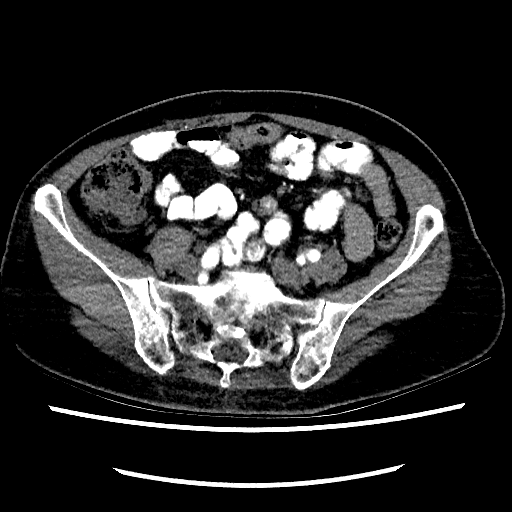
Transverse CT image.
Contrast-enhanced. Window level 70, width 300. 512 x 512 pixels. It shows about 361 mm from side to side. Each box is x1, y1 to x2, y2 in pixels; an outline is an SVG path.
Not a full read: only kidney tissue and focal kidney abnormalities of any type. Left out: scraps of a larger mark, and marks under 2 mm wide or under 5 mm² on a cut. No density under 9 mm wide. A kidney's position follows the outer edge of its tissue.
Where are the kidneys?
No kidney is on this slice, which lies about 3 cm below the level of the kidneys.
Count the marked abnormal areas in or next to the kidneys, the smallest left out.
None.